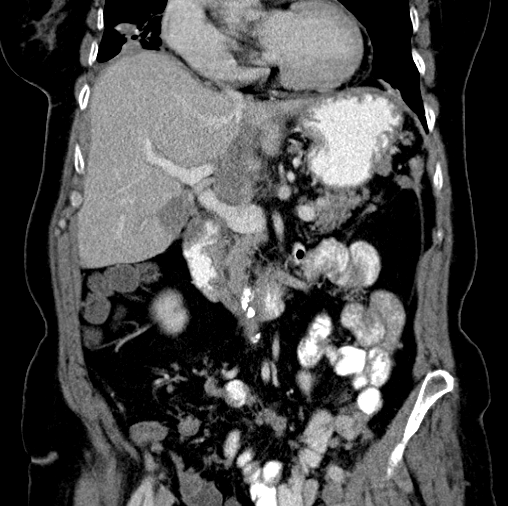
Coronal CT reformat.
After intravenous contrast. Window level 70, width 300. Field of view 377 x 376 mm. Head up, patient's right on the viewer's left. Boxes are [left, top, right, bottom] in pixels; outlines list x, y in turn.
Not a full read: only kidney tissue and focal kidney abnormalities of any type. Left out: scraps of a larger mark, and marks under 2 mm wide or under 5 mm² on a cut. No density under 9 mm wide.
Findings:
The right renal parenchyma is at [152, 290, 189, 334]. No left kidney on this image.
No focal lesion is recorded in the right kidney on this cut.